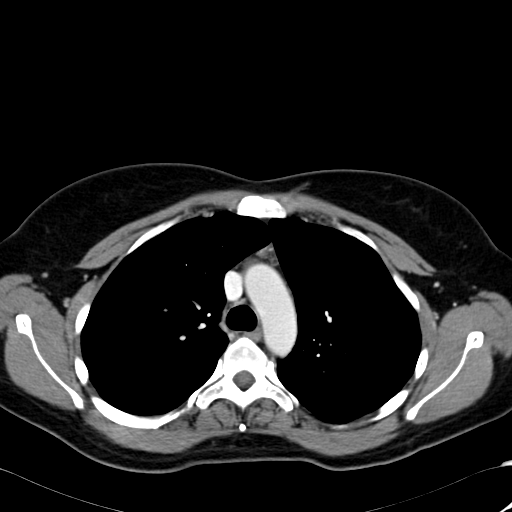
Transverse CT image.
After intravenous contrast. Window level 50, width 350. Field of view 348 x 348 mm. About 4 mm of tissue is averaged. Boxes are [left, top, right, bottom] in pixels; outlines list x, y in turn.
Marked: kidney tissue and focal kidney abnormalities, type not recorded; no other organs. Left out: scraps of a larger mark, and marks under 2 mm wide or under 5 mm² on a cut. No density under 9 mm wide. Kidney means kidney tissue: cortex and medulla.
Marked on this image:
The slice lies above the level of the kidneys, by about 18 cm; no kidney tissue is cut.